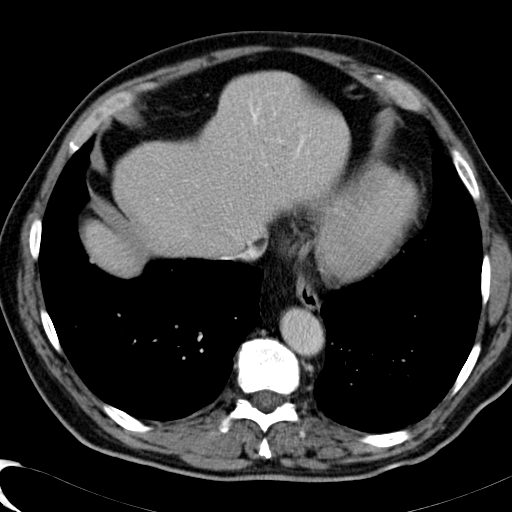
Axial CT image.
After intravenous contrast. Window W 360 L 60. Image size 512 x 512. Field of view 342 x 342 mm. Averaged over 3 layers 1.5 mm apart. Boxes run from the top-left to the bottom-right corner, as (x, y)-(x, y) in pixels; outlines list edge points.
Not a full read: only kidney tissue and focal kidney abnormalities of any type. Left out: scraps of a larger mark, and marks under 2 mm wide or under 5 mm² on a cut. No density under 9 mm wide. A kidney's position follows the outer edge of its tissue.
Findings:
No kidney is on this slice, which lies about 6 cm above the level of the kidneys.